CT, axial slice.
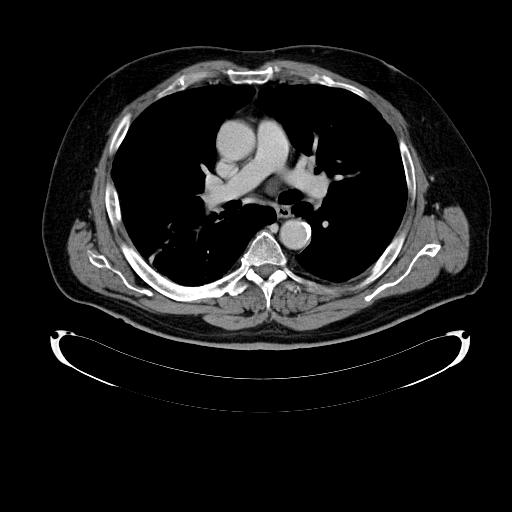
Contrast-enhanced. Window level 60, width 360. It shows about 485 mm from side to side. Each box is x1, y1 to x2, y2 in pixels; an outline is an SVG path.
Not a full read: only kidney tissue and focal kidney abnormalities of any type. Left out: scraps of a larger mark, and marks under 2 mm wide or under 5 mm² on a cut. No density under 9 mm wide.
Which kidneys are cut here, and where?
The slice lies above the level of the kidneys, by roughly 15 cm; no kidney tissue is cut.
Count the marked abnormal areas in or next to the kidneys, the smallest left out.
None.